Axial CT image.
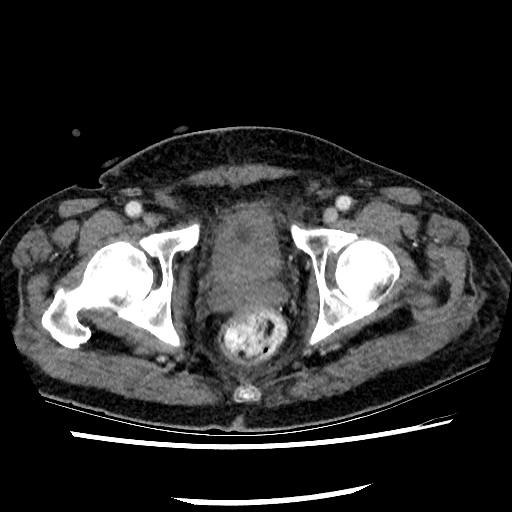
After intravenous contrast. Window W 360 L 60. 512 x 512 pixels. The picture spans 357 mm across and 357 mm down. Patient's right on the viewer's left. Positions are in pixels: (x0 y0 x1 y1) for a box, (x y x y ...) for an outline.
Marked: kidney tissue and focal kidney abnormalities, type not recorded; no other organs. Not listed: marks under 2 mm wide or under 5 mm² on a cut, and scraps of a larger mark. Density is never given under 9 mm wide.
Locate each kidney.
The slice lies below the level of the kidneys, by roughly 11 cm; no kidney tissue is cut.
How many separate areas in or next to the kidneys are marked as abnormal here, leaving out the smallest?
None.